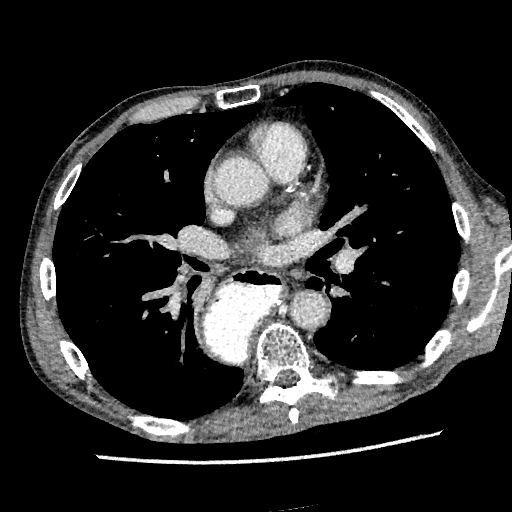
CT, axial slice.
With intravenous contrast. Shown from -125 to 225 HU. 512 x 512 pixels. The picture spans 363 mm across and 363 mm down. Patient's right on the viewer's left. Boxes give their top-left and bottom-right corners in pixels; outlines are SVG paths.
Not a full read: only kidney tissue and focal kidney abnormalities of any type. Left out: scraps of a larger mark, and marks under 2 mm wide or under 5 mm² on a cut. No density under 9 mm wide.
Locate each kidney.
The slice lies above the level of the kidneys, by about 9 cm; no kidney tissue is cut.
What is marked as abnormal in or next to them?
None.